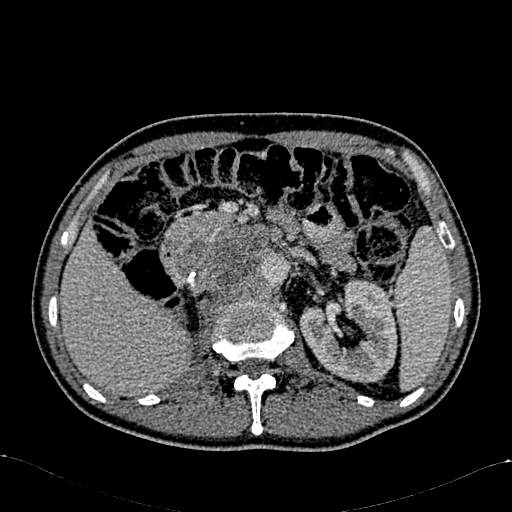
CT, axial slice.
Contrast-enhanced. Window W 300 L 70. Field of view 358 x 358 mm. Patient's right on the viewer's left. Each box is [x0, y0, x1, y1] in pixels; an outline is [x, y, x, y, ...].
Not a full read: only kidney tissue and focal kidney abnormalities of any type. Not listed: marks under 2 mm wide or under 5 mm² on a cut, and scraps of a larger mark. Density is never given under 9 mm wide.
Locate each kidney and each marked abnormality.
The right renal fossa holds no kidney. Left kidney tissue: outline [350, 280, 365, 280, 366, 282, 376, 283, 377, 285, 382, 287, 385, 290, 386, 294, 388, 295, 389, 306, 393, 312, 394, 325, 396, 329, 396, 334, 398, 335, 398, 350, 396, 351, 395, 363, 393, 364, 392, 369, 378, 382, 355, 382, 354, 380, 340, 378, 339, 376, 330, 373, 324, 366, 322, 366, 322, 364, 317, 360, 315, 354, 307, 346, 306, 341, 303, 338, 302, 331, 300, 330, 300, 316, 303, 314, 307, 307, 317, 307, 318, 309, 320, 309, 326, 321, 329, 323, 331, 332, 334, 337, 338, 340, 340, 346, 347, 349, 358, 348, 360, 342, 365, 337, 365, 334, 360, 329, 357, 323, 353, 322, 352, 320, 349, 320, 346, 316, 345, 285].
No focal abnormality is marked in the left kidney on this image.